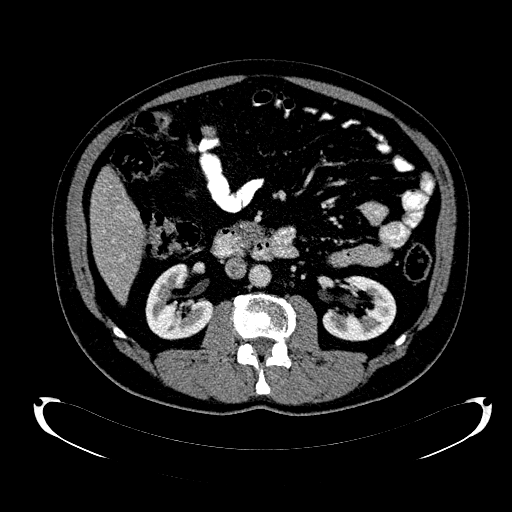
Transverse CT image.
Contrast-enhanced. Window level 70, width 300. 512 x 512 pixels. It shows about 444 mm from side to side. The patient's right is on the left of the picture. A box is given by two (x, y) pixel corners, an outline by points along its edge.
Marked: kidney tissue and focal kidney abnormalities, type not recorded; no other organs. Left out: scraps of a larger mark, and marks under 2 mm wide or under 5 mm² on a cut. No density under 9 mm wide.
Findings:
Right kidney tissue: (144, 262)-(215, 341), at the level of its middle third. Left kidney tissue: (321, 274)-(398, 343), at the level of its middle third.
No focal abnormality is recorded in either kidney on this cut.